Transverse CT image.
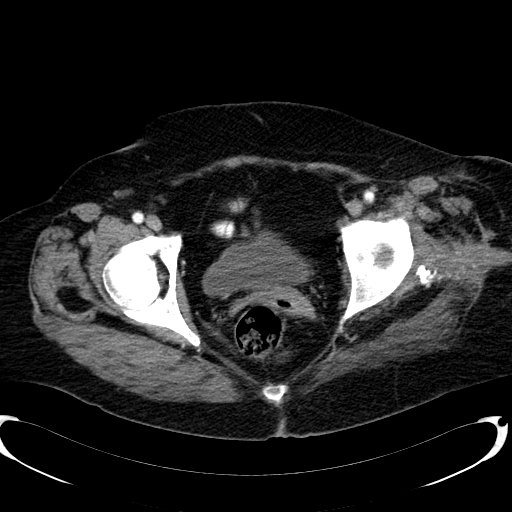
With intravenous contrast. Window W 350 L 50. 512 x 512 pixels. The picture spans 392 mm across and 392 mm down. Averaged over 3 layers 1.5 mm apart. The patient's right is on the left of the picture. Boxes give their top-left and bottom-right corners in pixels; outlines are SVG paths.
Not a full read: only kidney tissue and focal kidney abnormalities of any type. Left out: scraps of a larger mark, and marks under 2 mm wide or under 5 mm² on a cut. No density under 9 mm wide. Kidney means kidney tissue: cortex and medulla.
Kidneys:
No kidney is on this slice, which lies roughly 18 cm below the level of the kidneys.